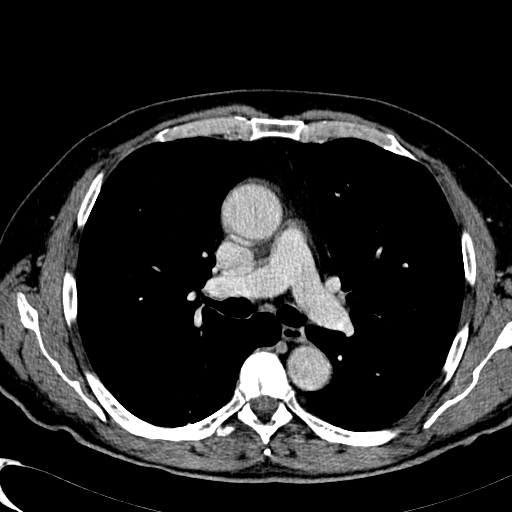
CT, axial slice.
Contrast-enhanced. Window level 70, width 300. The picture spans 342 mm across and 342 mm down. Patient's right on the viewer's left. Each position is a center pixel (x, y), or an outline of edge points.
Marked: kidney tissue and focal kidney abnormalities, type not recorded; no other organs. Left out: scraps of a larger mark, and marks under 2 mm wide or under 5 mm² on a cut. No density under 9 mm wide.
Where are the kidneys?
No kidney is on this slice, which lies roughly 16 cm above the level of the kidneys.
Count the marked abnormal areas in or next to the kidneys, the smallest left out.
None.